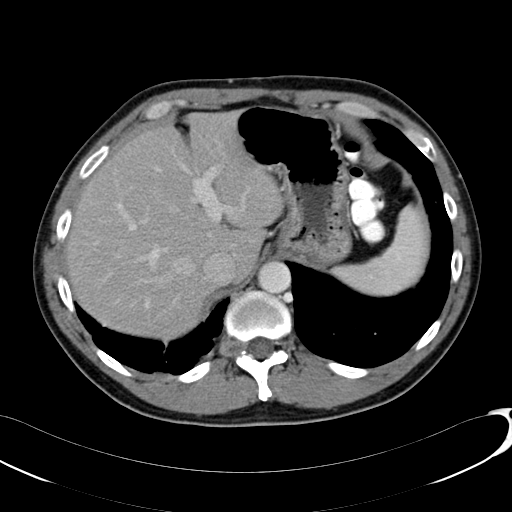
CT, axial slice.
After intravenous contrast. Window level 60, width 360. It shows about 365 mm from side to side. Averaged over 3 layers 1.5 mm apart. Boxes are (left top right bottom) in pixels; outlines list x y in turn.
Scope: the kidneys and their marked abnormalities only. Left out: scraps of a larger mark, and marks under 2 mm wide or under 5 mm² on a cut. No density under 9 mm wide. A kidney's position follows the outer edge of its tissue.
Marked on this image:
No kidney is on this slice, which lies roughly 3 cm above the level of the kidneys.